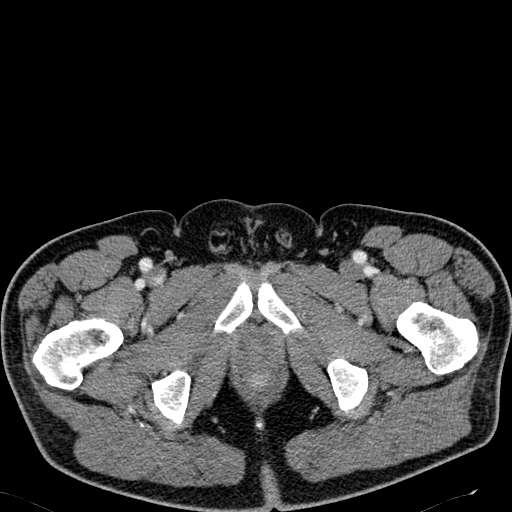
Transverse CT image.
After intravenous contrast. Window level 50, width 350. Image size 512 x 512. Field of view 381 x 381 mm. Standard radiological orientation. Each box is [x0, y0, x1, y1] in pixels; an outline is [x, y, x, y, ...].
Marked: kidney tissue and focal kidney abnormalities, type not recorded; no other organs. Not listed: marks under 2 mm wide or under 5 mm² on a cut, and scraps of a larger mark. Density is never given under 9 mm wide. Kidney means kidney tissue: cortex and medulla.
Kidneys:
The slice lies below the level of the kidneys, by about 24 cm; no kidney tissue is cut.